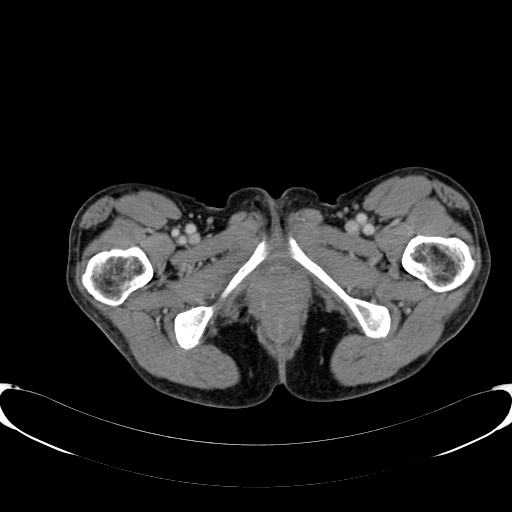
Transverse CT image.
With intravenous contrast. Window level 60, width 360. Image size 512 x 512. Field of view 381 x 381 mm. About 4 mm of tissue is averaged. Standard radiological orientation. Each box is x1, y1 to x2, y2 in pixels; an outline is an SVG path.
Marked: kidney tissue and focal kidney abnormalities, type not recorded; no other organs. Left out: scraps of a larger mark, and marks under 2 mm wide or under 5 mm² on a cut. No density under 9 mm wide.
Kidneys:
No kidney is on this slice, which lies roughly 18 cm below the level of the kidneys.